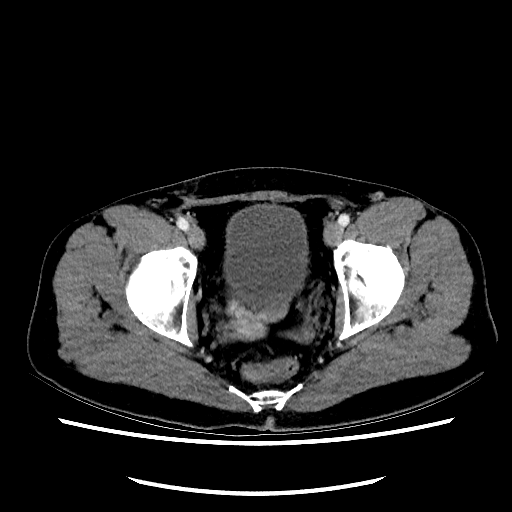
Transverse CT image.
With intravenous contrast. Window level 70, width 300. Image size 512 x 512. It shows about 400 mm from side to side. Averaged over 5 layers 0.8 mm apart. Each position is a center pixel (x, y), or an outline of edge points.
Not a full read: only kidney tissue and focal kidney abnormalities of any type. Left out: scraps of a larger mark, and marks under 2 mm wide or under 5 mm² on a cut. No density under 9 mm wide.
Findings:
This slice is about 16 cm below the level of the kidneys and shows no kidney.